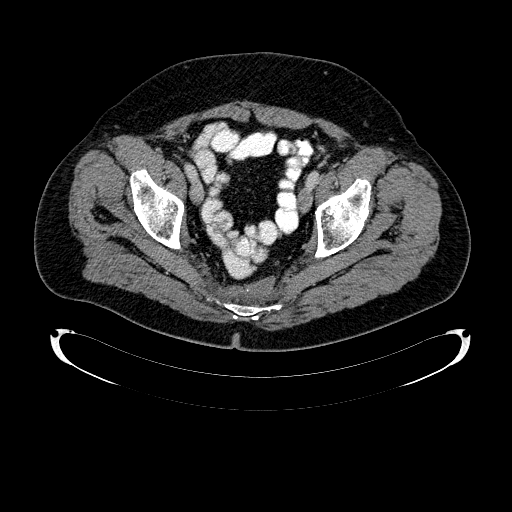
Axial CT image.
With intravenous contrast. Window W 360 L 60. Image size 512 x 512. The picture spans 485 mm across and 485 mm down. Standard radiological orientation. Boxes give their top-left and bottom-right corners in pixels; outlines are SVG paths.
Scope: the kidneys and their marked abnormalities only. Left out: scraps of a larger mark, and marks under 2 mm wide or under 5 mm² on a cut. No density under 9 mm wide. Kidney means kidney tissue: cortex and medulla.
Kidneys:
The slice lies below the level of the kidneys, by about 12 cm; no kidney tissue is cut.